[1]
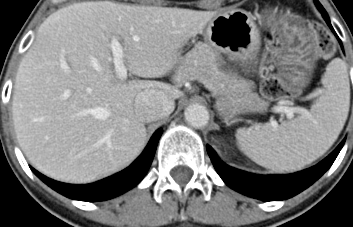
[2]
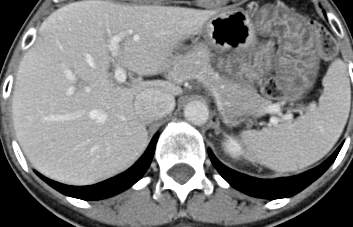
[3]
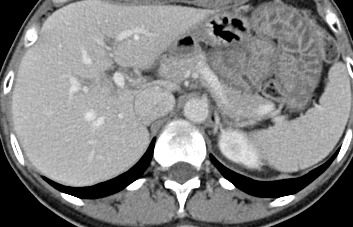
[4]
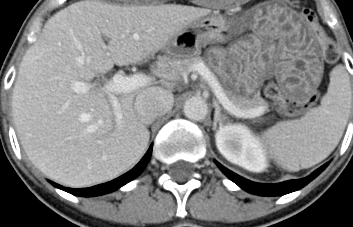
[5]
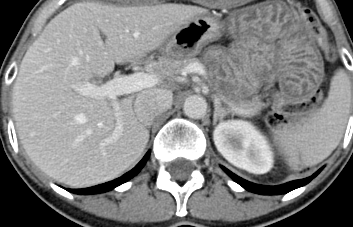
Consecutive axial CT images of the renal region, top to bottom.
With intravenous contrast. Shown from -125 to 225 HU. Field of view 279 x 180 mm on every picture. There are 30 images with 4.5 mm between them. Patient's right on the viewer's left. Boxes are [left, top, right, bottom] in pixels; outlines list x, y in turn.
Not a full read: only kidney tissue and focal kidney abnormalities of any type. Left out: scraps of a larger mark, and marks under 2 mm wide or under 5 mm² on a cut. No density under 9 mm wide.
Left kidney: first seen on image 2. On image 4, left kidney [213, 122, 270, 174]. Images 1 to 5: no abnormality recorded.
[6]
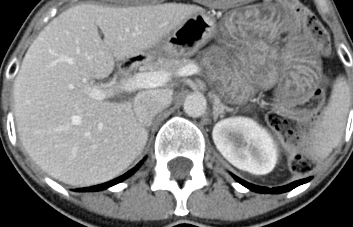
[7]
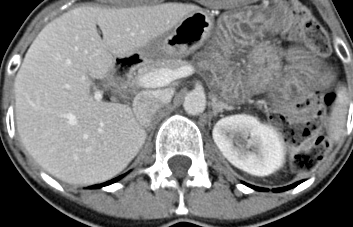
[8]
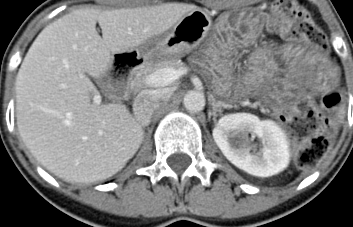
Image 7: left kidney [211, 112, 286, 178]. The left kidney shows an abnormality that goes on past image 8.
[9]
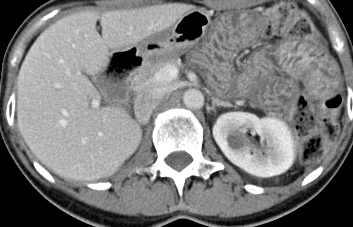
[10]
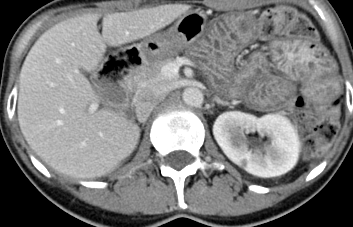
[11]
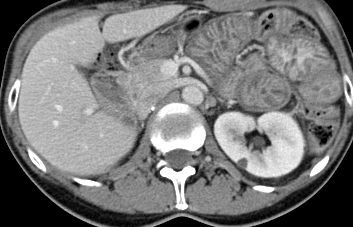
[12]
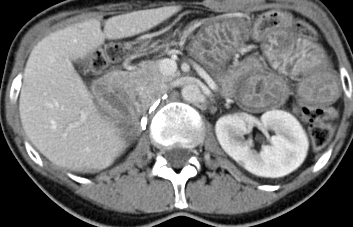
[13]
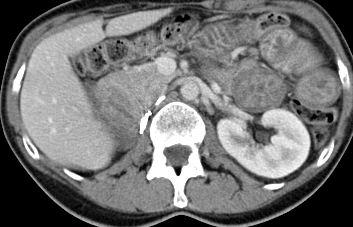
On image 13, left kidney [216, 107, 312, 180]. Abnormality of the left kidney, medial upper pole, 15 by 11 mm, on images 8 to 10, widest on image 9 at [226, 134, 244, 151]; mean about 30 HU, lower than the kidney tissue beside it (about 125 HU). Abnormality of the left kidney, posteromedial part, at the junction of the interpolar region and upper pole, 10 by 9 mm, on images 10 to 12, widest on image 11 at [236, 156, 249, 171].
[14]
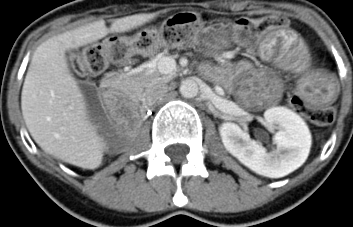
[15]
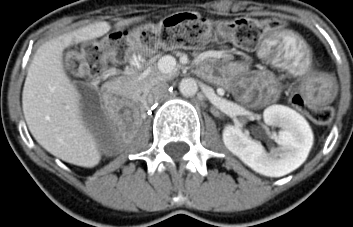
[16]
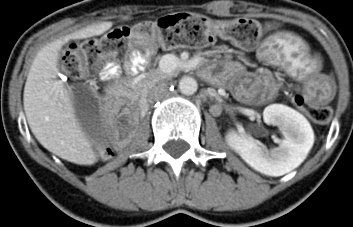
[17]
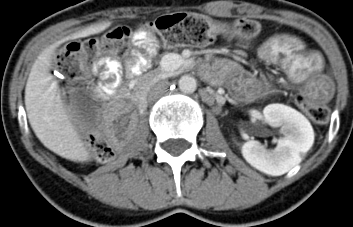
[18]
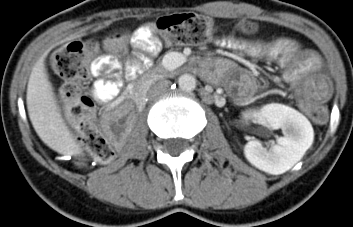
Image 14: left kidney [219, 105, 313, 180]. Abnormality of the left kidney, posterolateral part, at the junction of the lower pole and interpolar region, 7 by 6 mm, seen on image 17, [297, 151, 307, 161].
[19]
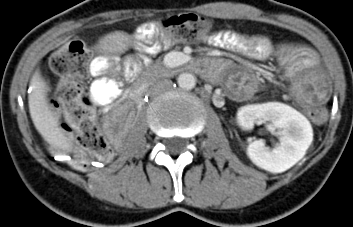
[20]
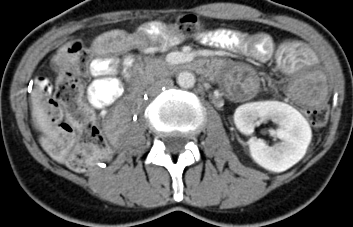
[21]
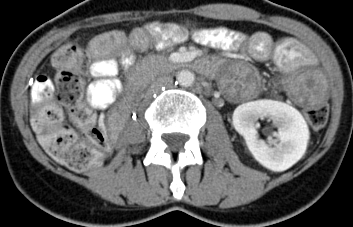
Image 20: left kidney [232, 99, 313, 173]. No abnormality is marked on images 19 to 21.
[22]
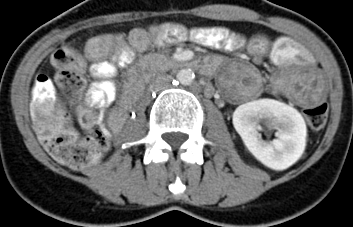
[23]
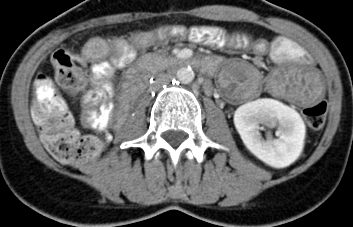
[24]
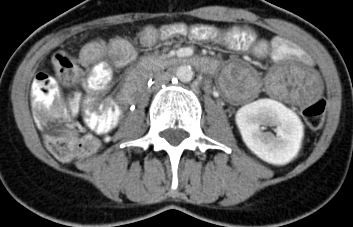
On image 22, left kidney [231, 97, 309, 172]. No abnormality is marked on images 22 to 24.
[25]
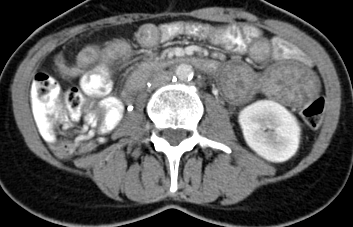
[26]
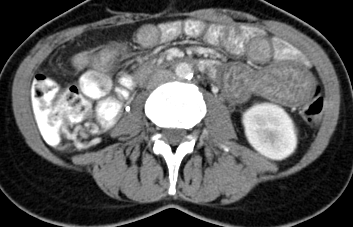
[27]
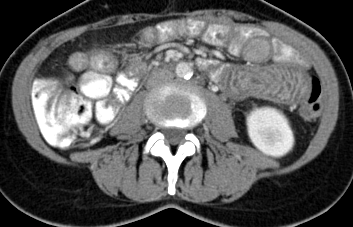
On image 27, left kidney [245, 105, 295, 159]. No abnormality is marked on images 25 to 27.
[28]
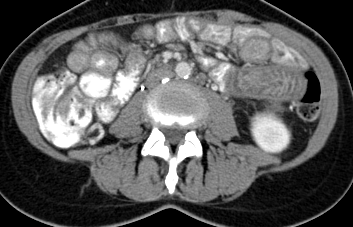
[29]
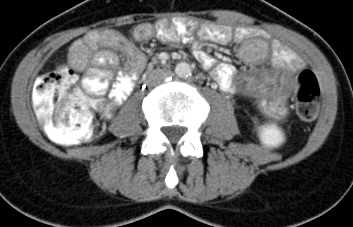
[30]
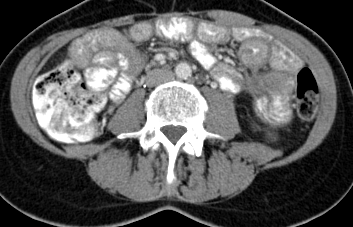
Image 28: left kidney [251, 112, 290, 154]. Images 28 to 30: no abnormality recorded. Left kidney: last seen on image 29.
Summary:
There is no right kidney.
Left kidney: about 13 cm long, about 220 mL of kidney tissue, three marked abnormalities.